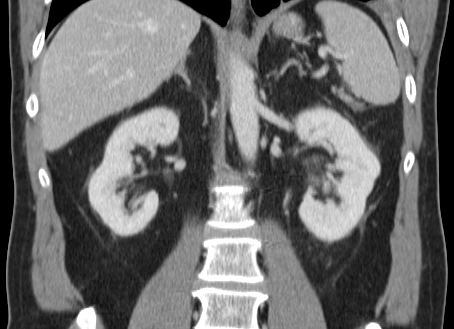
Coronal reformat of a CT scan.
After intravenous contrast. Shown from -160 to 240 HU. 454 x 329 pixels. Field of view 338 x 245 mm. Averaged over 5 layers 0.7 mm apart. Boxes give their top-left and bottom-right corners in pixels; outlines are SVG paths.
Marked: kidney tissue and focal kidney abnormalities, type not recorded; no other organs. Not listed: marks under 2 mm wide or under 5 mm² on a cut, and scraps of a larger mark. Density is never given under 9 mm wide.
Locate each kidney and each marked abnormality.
The right renal parenchyma is at x1=86 y1=107 x2=181 y2=238. The left renal parenchyma is at x1=294 y1=106 x2=383 y2=242.
Focal lesion of the left kidney, at x1=321 y1=177 x2=330 y2=184; only its edge is cut here.
The right kidney shows no marked focal lesion here.